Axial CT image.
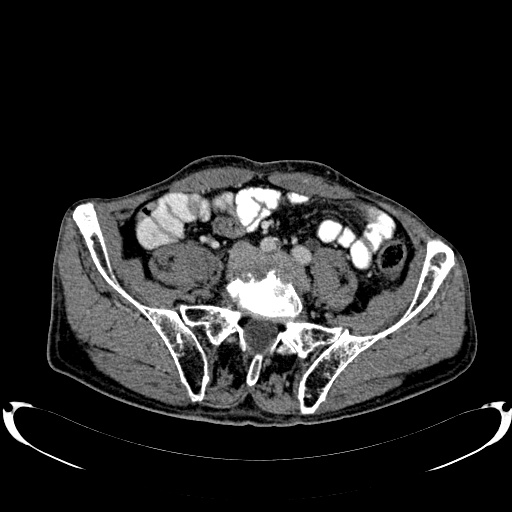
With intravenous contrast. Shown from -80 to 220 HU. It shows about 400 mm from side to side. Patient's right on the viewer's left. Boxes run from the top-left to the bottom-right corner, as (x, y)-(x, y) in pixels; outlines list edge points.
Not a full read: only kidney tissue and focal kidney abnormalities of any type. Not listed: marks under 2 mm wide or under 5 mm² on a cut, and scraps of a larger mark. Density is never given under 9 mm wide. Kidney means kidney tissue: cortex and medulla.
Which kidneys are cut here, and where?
The slice lies below the level of the kidneys, by about 5 cm; no kidney tissue is cut.
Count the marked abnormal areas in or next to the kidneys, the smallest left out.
None.